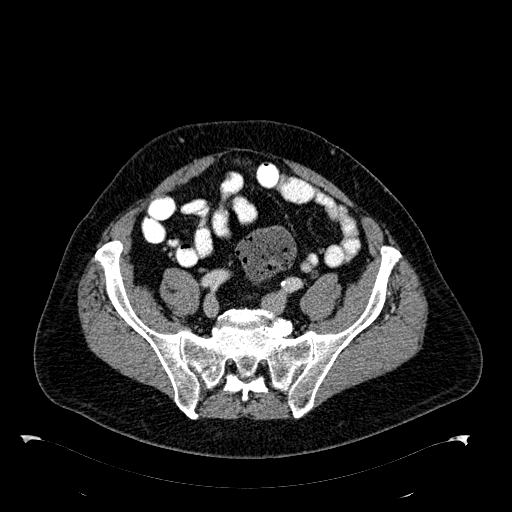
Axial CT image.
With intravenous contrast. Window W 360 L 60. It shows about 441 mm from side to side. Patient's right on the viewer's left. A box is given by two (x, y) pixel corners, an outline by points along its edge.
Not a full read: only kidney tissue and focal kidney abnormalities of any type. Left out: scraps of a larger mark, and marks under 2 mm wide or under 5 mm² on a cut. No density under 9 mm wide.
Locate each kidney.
This slice is about 9 cm below the level of the kidneys and shows no kidney.
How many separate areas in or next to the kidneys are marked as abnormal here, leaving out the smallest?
None.